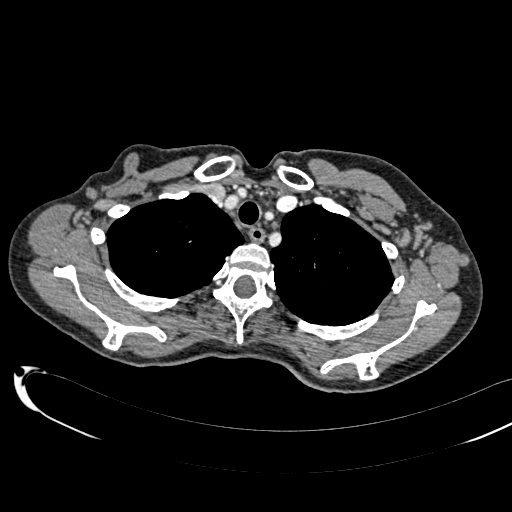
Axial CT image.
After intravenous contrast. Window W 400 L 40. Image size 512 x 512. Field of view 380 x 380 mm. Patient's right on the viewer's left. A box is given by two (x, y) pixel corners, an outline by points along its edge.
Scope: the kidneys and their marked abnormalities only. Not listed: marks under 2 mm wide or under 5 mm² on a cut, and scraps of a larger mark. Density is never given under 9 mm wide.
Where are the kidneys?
This slice is roughly 21 cm above the level of the kidneys and shows no kidney.
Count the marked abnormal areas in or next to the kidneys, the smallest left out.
None.